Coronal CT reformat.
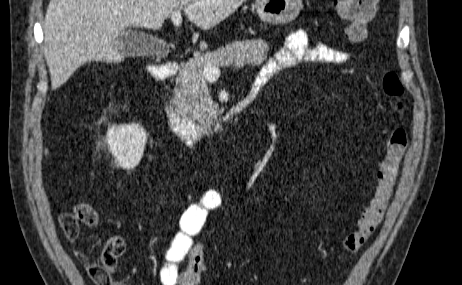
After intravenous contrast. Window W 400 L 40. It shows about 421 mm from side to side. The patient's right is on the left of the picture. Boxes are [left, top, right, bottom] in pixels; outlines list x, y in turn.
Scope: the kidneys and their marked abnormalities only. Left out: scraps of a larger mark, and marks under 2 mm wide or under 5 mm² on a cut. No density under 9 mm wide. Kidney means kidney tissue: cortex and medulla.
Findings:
Right kidney [104, 122, 150, 172]. No left kidney on this image.
No focal abnormality is marked in the right kidney on this image.